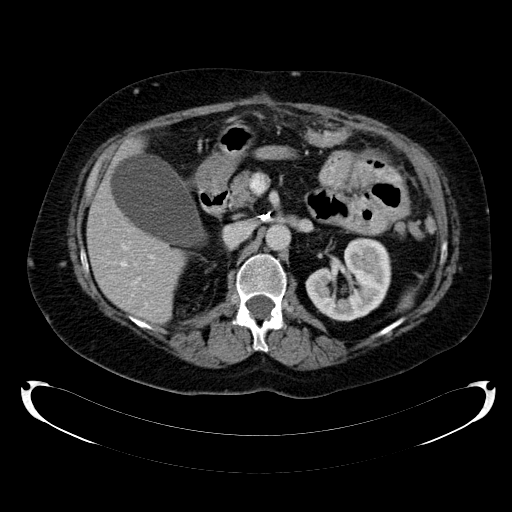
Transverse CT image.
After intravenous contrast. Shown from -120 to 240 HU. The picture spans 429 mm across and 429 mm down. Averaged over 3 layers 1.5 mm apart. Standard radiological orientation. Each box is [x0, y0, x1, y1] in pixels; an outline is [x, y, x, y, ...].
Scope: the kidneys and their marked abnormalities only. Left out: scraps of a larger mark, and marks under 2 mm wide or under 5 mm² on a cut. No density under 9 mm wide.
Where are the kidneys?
The right kidney is absent. The left renal parenchyma is at [304, 237, 392, 323].
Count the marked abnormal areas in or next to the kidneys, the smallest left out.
None to list on this cut.